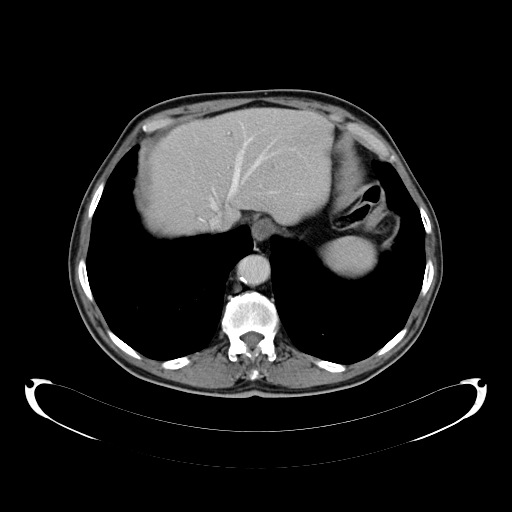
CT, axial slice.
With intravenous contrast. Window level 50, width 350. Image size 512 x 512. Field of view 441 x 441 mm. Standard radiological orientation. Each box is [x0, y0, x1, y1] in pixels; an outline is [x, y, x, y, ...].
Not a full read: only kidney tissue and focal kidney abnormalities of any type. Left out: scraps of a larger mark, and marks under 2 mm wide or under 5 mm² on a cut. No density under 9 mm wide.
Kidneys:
The slice lies above the level of the kidneys, by roughly 3 cm; no kidney tissue is cut.